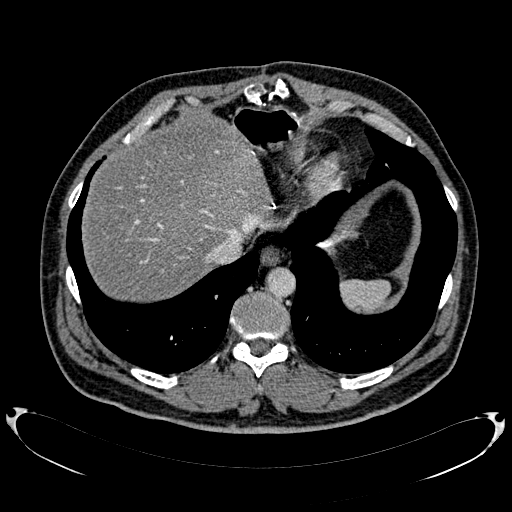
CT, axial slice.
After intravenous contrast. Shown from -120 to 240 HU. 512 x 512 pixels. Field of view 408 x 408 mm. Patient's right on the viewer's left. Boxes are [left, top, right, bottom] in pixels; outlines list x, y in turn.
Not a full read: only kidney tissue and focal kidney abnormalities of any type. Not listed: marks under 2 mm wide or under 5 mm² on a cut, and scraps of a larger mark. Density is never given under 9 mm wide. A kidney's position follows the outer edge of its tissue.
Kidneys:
The slice lies above the level of the kidneys, by roughly 8 cm; no kidney tissue is cut.